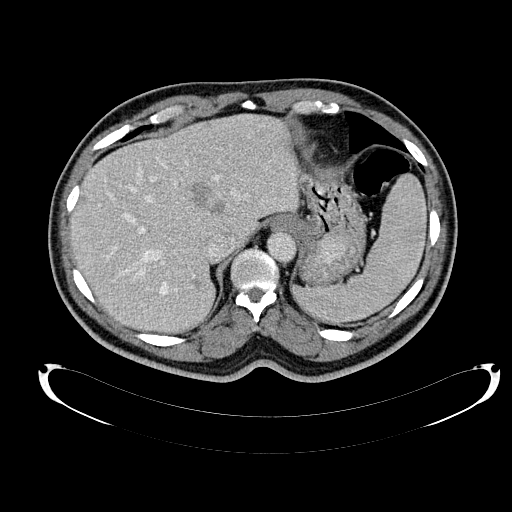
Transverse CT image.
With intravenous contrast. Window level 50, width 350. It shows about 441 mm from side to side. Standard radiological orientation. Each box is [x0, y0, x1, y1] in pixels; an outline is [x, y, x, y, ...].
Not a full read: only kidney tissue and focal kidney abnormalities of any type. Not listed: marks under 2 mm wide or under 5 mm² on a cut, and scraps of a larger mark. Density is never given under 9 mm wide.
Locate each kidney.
The slice lies above the level of the kidneys, by about 3 cm; no kidney tissue is cut.
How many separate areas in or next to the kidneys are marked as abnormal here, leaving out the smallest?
None.